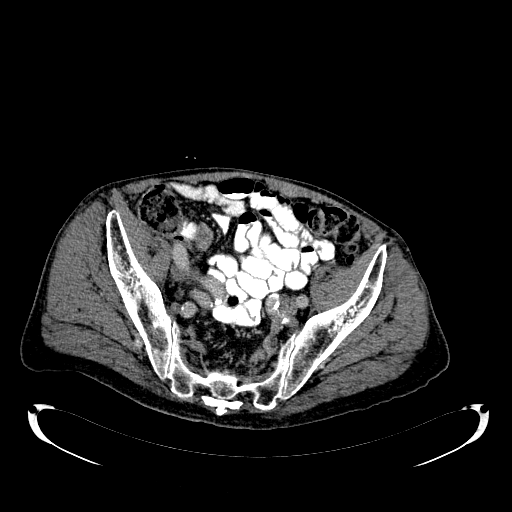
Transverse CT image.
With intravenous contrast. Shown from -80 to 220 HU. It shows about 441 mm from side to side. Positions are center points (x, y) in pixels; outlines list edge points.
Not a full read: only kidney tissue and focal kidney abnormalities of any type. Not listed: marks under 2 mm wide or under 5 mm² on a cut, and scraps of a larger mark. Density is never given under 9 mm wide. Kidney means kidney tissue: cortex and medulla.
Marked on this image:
This slice is about 6 cm below the level of the kidneys and shows no kidney.